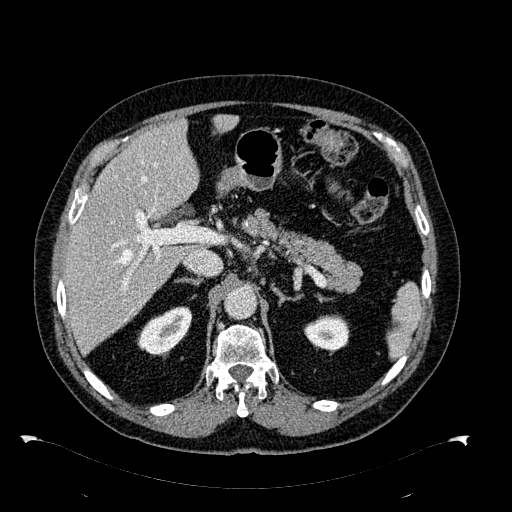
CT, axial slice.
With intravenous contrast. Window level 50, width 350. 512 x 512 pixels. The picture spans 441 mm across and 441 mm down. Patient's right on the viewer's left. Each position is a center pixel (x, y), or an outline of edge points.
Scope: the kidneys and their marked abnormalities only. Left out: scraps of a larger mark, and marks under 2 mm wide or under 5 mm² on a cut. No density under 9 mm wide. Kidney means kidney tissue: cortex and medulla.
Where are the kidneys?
Right kidney tissue: outline (175, 308) (187, 308) (192, 313) (192, 323) (190, 324) (185, 336) (178, 344) (170, 351) (163, 354) (150, 354) (145, 349) (140, 347) (139, 334) (144, 328) (144, 326) (151, 319) (162, 316) (167, 311), at the level of its upper pole. Left kidney tissue: outline (333, 315) (338, 315) (345, 320) (348, 324) (349, 334) (345, 346) (337, 349) (336, 351) (330, 351) (329, 349) (318, 347) (312, 344) (304, 332) (304, 326) (314, 322) (322, 316), cut through its upper pole.
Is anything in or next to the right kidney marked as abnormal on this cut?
No. No lesion is recorded in the right kidney on this cut.
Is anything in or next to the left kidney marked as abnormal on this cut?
No. The left kidney shows no marked lesion here.